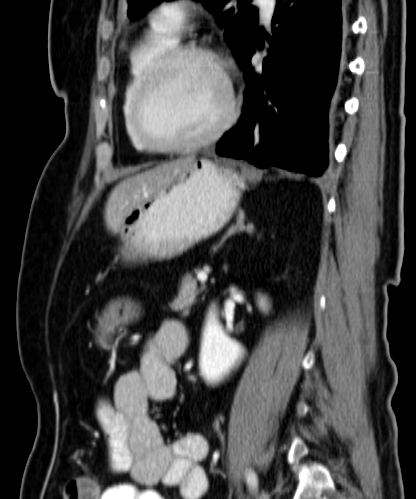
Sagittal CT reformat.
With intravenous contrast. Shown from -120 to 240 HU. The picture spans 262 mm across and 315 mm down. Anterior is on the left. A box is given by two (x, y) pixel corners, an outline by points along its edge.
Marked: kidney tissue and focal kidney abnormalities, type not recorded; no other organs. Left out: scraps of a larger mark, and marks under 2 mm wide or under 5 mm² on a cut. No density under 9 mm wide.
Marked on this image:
Left kidney tissue: outline (212, 311) (217, 314) (219, 323) (223, 331) (227, 333) (228, 336) (241, 347) (241, 354) (238, 356) (236, 363) (227, 371) (225, 377) (218, 381) (207, 381) (204, 378) (204, 375) (202, 373) (202, 365) (200, 361) (202, 338) (206, 322) (209, 314).
No focal abnormality is marked in the left kidney on this image.